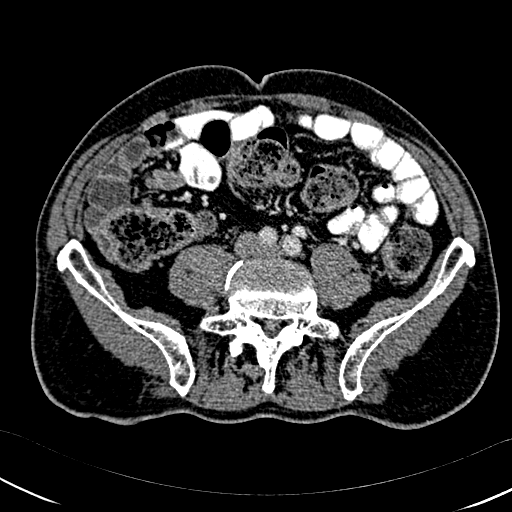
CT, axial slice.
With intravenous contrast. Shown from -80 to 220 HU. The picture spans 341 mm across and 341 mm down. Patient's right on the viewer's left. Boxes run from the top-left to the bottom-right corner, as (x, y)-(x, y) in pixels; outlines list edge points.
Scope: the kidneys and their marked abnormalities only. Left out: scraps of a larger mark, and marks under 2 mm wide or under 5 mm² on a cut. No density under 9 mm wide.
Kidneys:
No kidney is on this slice, which lies roughly 5 cm below the level of the kidneys.